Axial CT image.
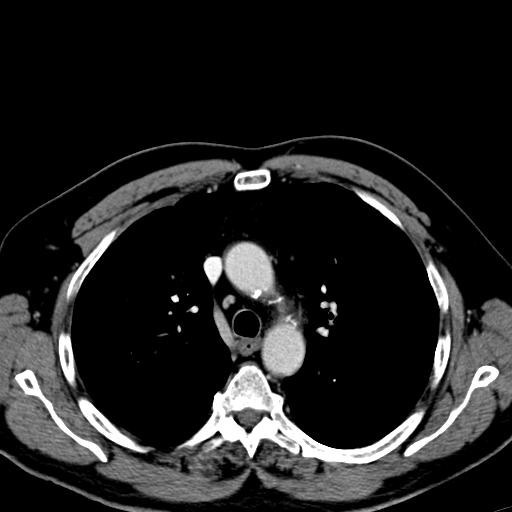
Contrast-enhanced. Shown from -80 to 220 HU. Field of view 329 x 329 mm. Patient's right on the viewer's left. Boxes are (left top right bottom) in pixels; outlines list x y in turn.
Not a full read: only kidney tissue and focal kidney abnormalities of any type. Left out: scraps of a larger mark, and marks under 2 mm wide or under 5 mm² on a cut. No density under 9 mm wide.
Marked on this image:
This slice is roughly 15 cm above the level of the kidneys and shows no kidney.